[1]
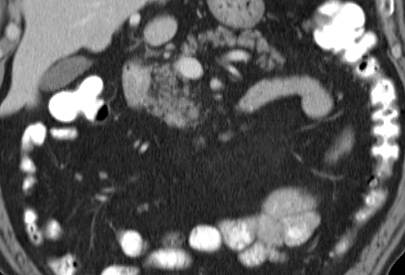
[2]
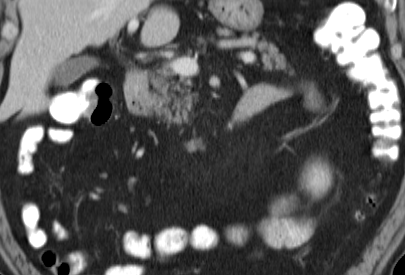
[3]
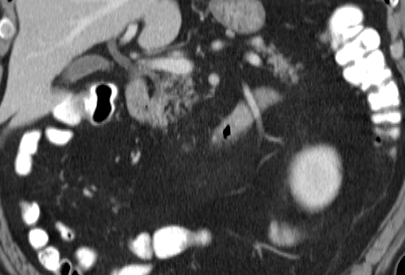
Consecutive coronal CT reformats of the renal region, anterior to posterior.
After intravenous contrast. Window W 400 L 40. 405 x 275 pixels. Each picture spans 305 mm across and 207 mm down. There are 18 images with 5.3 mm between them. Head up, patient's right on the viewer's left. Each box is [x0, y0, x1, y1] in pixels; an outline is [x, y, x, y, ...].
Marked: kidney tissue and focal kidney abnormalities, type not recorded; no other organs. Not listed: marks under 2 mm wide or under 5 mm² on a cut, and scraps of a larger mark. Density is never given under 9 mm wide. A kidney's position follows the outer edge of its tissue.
Left kidney: first seen on image 2. Images 1 to 3: no lesion recorded.
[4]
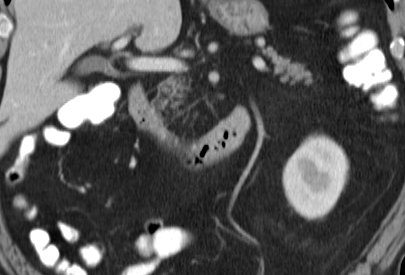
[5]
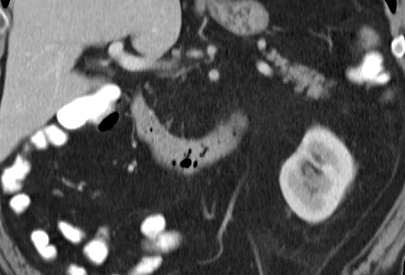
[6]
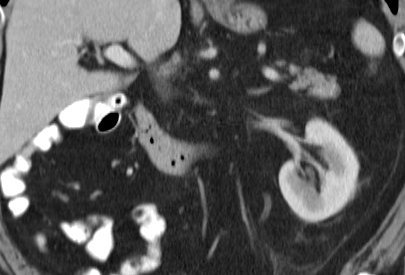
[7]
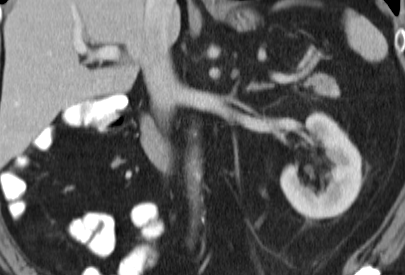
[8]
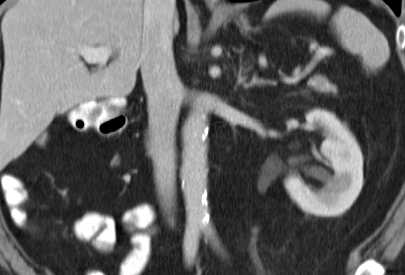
On image 8, left kidney [284, 107, 365, 219]. No lesion is marked on images 4 to 8.
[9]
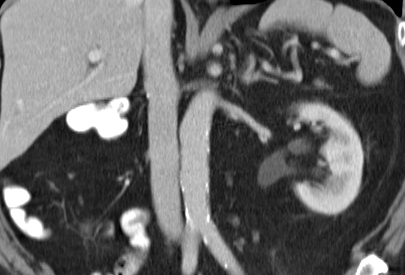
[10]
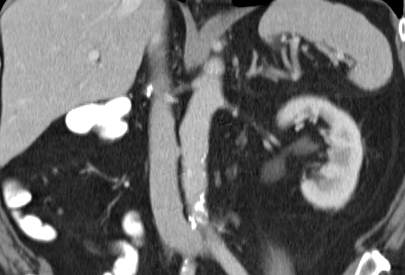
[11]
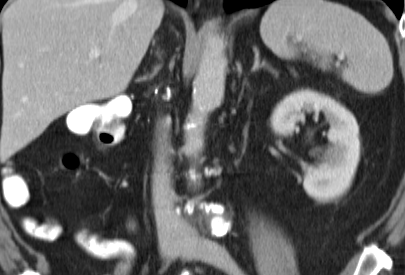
Image 11: left kidney [268, 87, 362, 204].
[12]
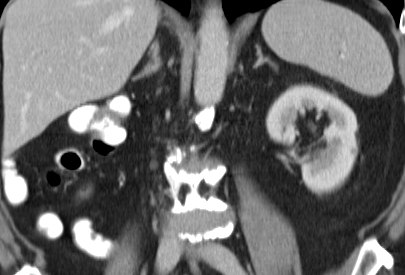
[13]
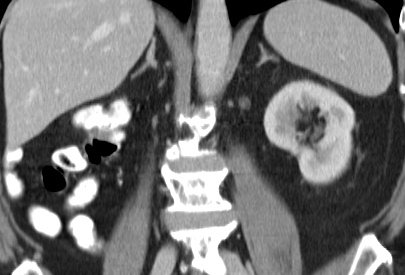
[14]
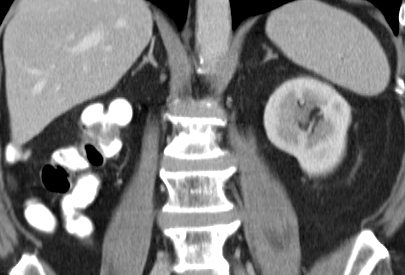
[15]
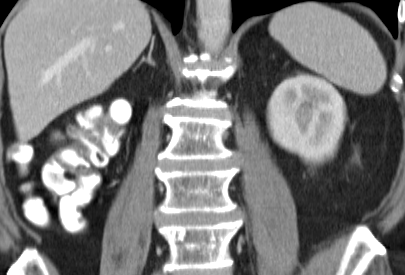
On image 15, left kidney [266, 72, 348, 164]. 6 by 5 mm lesion of the left kidney, posterolateral middle third, seen from image 12 to 13; on image 13 it is at [351, 146, 361, 155].
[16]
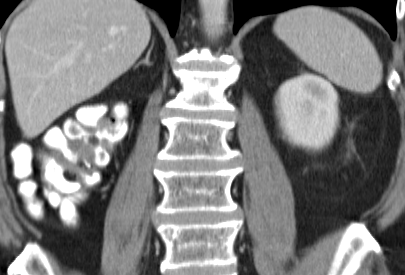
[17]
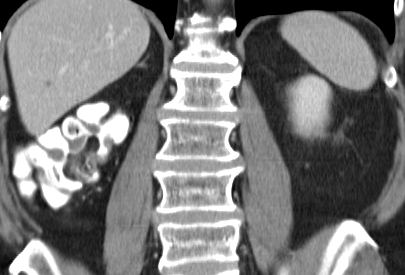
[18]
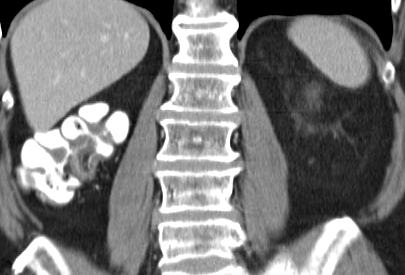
No lesion is marked on images 16 to 18. Left kidney: last seen on image 17.
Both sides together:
The right renal fossa holds no kidney.
Left kidney: about 13 cm long, about 200 mL of kidney tissue, one marked lesion.